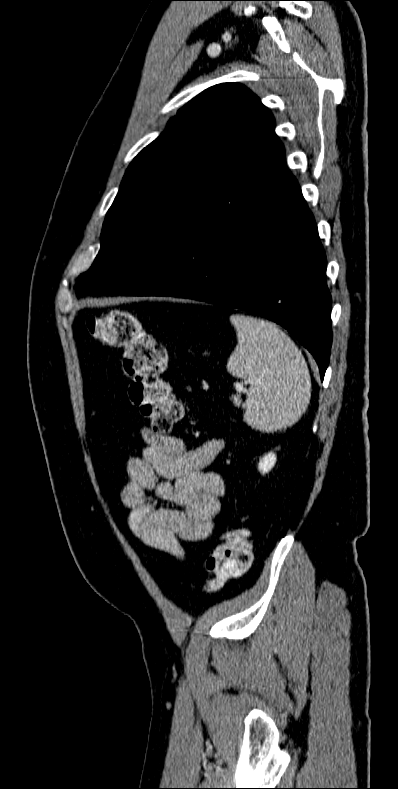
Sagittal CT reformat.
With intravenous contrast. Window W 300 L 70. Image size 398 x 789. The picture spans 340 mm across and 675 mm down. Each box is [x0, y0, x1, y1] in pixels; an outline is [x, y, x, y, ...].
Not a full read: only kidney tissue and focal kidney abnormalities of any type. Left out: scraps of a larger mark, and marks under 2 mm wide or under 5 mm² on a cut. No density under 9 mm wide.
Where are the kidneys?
Left kidney [259, 452, 279, 475].
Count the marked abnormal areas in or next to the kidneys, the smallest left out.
None.
The left kidney shows no marked focal abnormality here.